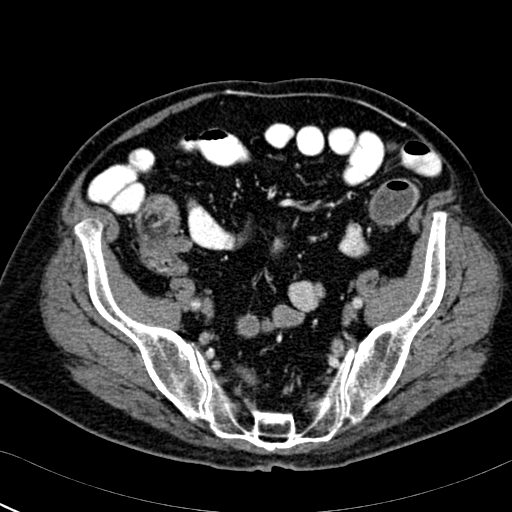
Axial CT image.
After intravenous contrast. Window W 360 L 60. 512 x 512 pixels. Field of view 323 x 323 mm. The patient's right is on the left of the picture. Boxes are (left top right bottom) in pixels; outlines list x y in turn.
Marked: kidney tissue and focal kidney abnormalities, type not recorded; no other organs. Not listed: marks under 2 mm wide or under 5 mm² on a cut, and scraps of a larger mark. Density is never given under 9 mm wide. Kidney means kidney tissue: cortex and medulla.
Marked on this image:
No kidney is on this slice, which lies about 9 cm below the level of the kidneys.